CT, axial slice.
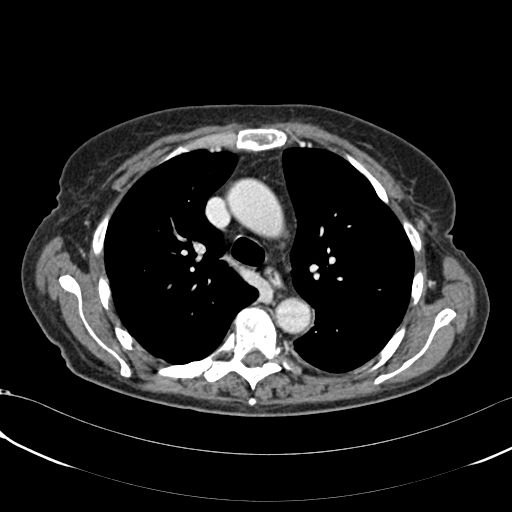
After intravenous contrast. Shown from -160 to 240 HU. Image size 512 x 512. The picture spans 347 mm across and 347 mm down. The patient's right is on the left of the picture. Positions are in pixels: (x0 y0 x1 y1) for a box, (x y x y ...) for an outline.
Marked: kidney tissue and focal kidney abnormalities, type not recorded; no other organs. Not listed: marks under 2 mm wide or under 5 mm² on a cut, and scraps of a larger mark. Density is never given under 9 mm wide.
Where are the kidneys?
This slice is about 14 cm above the level of the kidneys and shows no kidney.
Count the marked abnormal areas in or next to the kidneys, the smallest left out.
None.